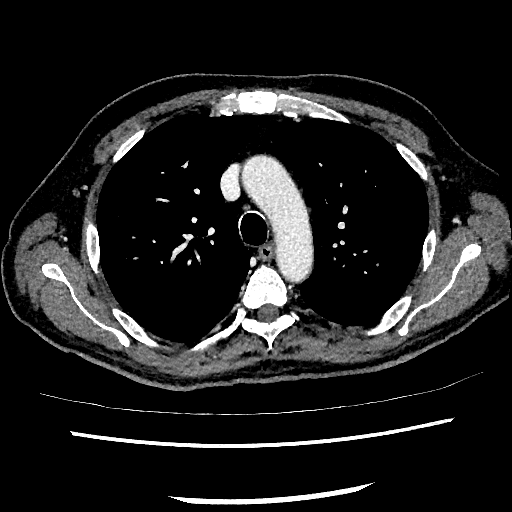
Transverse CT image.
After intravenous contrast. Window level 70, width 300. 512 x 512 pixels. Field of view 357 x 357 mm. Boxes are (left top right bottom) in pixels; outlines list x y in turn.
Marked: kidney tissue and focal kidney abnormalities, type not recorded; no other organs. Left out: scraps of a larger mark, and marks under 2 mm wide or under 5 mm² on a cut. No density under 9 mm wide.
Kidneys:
The slice lies above the level of the kidneys, by about 18 cm; no kidney tissue is cut.